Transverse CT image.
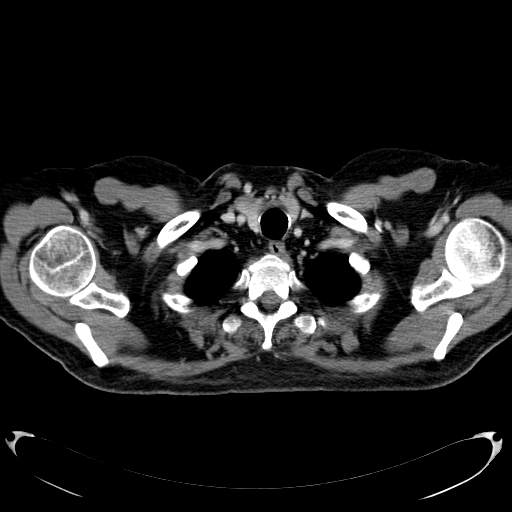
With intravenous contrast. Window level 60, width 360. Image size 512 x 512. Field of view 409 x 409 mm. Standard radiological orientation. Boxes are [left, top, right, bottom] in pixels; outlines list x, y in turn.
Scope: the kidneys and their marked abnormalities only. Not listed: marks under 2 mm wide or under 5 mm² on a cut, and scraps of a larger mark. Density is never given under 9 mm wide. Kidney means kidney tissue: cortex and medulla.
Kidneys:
The slice lies above the level of the kidneys, by roughly 24 cm; no kidney tissue is cut.